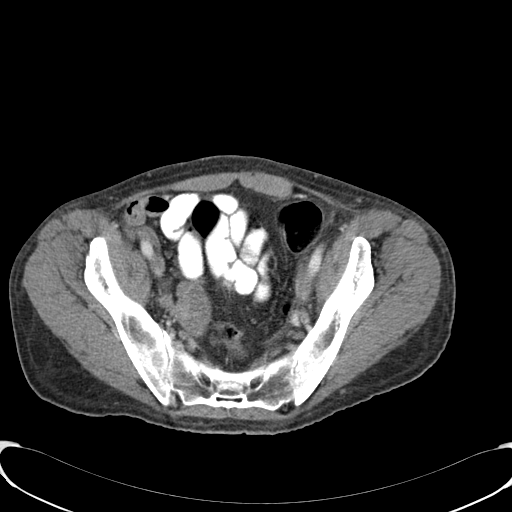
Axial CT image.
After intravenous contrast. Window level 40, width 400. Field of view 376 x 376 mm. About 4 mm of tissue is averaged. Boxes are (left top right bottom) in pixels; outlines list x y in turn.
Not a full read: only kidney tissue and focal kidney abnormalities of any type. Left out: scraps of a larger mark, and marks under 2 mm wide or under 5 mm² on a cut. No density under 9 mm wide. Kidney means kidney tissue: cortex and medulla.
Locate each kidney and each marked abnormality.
No kidney is on this slice, which lies about 11 cm below the level of the kidneys.